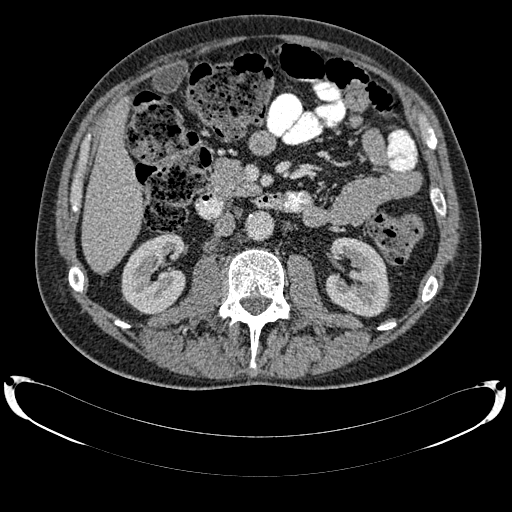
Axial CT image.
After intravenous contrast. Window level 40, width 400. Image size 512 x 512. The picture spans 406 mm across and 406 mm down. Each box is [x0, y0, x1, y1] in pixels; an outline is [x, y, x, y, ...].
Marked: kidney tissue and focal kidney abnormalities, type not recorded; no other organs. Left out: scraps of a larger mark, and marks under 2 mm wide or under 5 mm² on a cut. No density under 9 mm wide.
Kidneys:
The right renal parenchyma is at [120, 232, 187, 317]. Left kidney [324, 236, 391, 320], cut through its middle third.
No focal abnormality is marked in either kidney on this image.